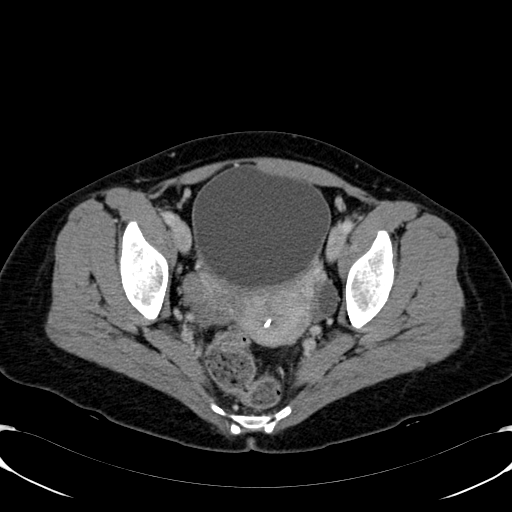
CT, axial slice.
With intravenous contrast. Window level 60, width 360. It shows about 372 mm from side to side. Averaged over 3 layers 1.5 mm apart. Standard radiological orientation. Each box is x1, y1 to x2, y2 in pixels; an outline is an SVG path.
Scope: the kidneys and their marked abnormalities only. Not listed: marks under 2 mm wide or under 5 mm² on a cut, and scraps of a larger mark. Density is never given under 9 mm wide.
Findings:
This slice is about 12 cm below the level of the kidneys and shows no kidney.